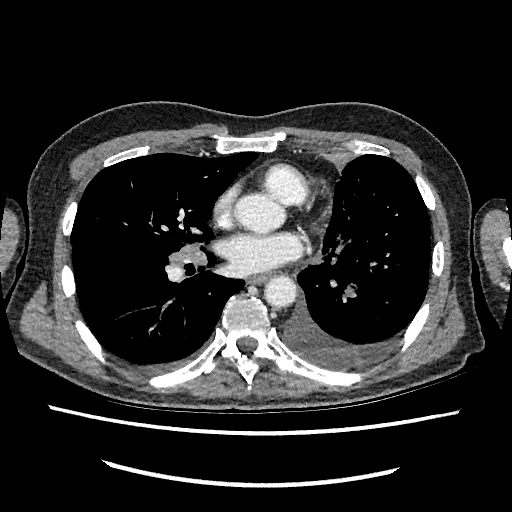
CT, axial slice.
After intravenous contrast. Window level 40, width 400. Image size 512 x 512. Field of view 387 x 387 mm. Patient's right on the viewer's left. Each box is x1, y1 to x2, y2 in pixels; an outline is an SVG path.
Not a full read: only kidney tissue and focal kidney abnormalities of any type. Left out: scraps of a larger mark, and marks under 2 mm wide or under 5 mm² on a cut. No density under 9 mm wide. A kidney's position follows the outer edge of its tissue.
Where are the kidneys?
This slice is about 13 cm above the level of the kidney and shows no kidney.
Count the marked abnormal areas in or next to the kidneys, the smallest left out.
None.